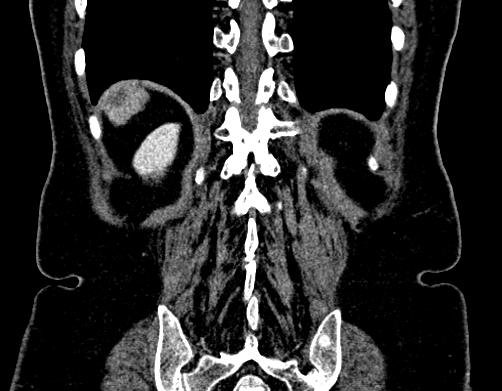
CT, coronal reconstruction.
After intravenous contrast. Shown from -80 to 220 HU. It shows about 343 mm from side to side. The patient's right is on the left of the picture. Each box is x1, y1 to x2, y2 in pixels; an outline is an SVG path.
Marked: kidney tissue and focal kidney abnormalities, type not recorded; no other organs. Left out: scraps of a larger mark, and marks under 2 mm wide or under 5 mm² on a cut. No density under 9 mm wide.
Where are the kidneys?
Right kidney tissue: outline M166 123H173L177 125L179 128L178 146L171 162L168 166H165L163 168L162 174H155L152 176L140 175L132 168V160L134 158L136 150L152 132L161 125Z. No left kidney on this image.
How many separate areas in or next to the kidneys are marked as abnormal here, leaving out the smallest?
None.
No focal abnormality is marked in the right kidney on this image.